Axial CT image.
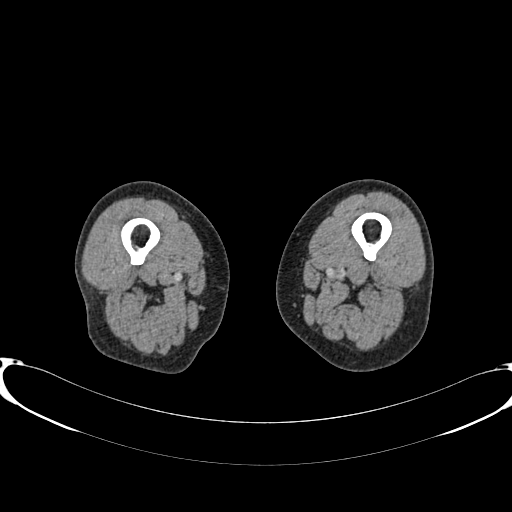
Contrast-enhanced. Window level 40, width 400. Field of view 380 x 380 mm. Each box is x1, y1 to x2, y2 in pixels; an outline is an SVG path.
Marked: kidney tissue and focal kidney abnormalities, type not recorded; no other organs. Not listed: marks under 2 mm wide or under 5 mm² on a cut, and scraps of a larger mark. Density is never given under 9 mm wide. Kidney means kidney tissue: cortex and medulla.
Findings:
This slice is roughly 40 cm below the level of the kidneys and shows no kidney.